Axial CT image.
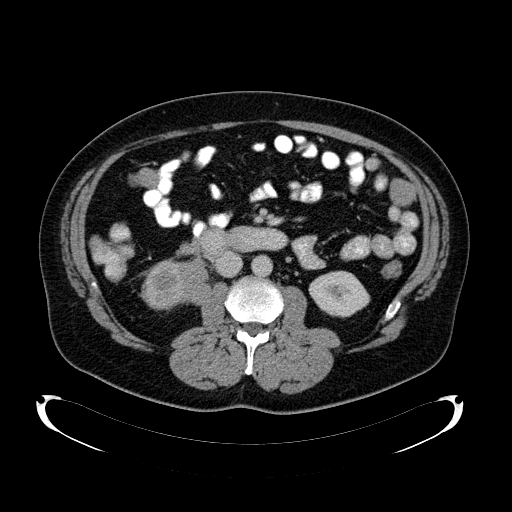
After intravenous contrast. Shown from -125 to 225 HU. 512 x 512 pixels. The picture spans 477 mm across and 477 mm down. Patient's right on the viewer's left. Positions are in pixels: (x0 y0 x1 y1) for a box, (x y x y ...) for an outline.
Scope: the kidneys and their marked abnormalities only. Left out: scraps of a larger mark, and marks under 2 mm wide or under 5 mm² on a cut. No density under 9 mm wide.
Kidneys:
Right kidney tissue: in two parts, outline (164 261 173 261 176 263 184 261 190 262 189 266 181 266 179 268 182 269 184 273 183 277 180 279 180 285 183 294 191 303 180 302 173 307 160 309 148 302 144 294 146 278 153 267) and (201 283 213 305), cut through its lower pole. Left kidney tissue: (308 269 371 319); the slice crosses its lower pole.
The right kidney has an abnormality of 39 x 31 mm, medial part, at (178 261 212 304); attenuation near 65 HU, close to the kidney tissue beside it (about 75 HU).
No focal abnormality is marked in the left kidney on this image.